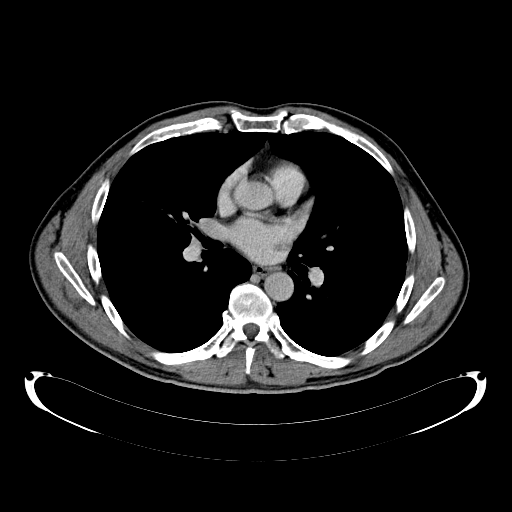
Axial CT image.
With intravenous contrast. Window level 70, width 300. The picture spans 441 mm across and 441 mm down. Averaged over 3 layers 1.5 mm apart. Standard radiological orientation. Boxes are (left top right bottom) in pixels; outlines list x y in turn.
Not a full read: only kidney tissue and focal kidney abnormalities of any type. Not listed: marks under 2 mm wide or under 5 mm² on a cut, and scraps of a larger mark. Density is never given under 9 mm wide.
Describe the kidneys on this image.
The slice lies above the level of the kidneys, by roughly 15 cm; no kidney tissue is cut.